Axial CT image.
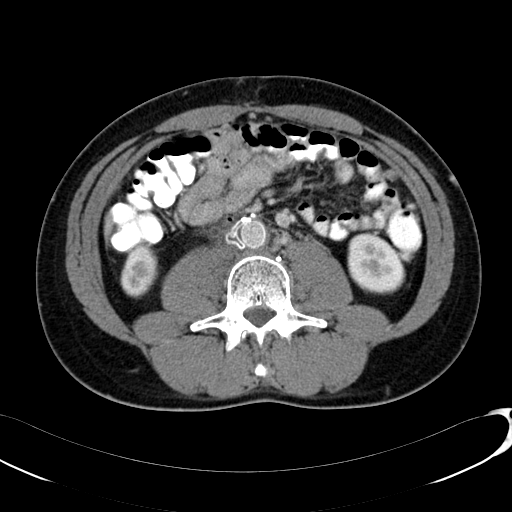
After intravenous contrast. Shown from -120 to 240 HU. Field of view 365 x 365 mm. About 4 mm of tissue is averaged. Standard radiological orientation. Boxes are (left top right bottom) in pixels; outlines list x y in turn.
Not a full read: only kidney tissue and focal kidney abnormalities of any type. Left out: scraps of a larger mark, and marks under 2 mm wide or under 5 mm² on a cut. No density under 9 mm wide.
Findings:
Right kidney tissue: outline (139 247 149 247 156 255 157 278 146 293 140 296 130 296 123 289 122 272 129 255), cut through its lower third. Left kidney tissue: outline (367 233 382 238 392 248 396 250 398 259 401 261 404 268 403 282 396 290 392 290 391 292 372 292 371 290 362 288 352 278 348 264 349 241 352 237 357 236 358 234), at the level of its lower third.
No focal abnormality is marked in either kidney on this image.